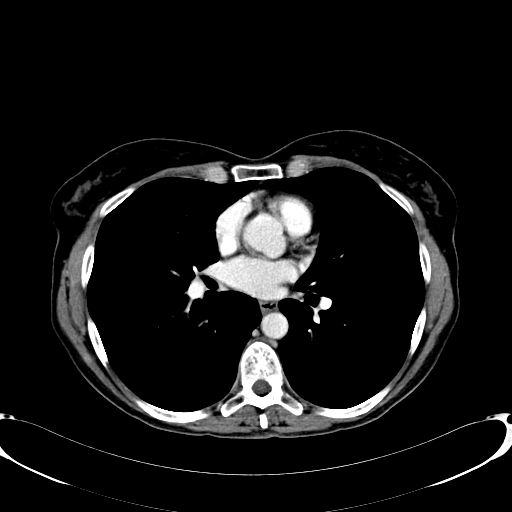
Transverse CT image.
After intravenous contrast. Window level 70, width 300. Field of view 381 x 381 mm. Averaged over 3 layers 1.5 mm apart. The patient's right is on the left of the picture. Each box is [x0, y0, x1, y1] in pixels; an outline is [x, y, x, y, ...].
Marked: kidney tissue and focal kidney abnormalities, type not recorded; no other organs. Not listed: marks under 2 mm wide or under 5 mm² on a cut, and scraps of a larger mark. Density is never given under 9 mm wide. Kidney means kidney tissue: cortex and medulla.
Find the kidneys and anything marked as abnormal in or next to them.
The slice lies above the level of the kidneys, by roughly 12 cm; no kidney tissue is cut.